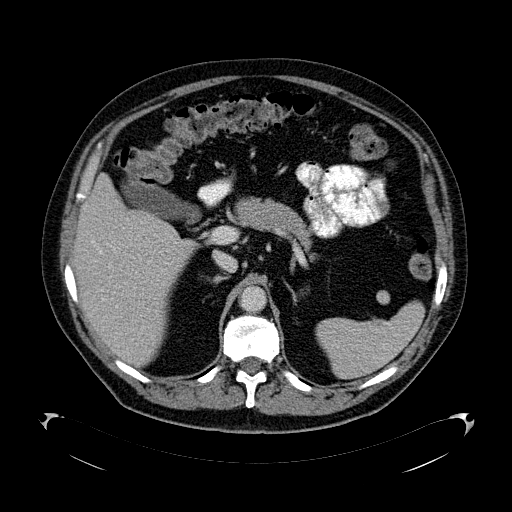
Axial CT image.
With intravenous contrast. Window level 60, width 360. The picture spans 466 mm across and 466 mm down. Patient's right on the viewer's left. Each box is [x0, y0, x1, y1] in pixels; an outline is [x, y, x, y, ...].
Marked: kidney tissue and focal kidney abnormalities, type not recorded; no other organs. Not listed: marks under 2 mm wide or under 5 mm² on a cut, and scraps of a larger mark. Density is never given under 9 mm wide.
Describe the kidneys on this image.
This slice is less than 3 cm above the level of the kidneys and shows no kidney.